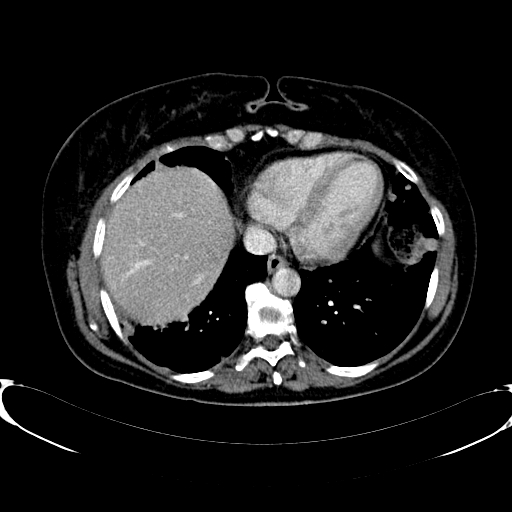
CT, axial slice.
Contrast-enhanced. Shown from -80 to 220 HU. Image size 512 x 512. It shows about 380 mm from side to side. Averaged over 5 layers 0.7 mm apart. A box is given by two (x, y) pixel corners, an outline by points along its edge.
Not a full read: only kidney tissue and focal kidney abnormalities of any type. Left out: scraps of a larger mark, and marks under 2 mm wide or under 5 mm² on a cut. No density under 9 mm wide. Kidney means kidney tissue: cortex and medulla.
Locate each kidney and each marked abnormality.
No kidney is on this slice, which lies roughly 5 cm above the level of the kidneys.